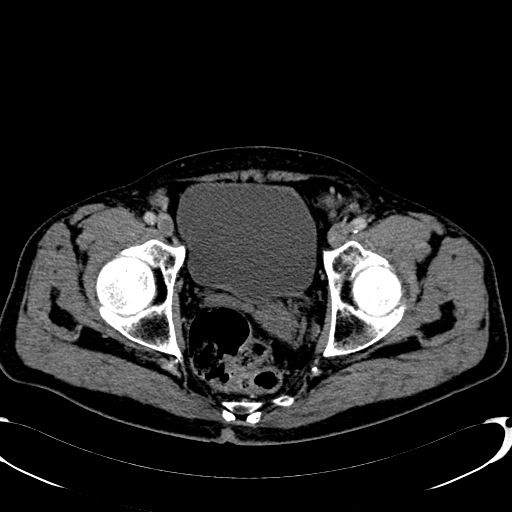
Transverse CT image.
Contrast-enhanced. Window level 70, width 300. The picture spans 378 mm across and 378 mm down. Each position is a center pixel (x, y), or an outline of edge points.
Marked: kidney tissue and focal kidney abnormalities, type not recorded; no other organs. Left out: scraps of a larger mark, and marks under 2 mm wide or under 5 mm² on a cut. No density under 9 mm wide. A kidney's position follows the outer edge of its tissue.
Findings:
The slice lies below the level of the kidneys, by about 12 cm; no kidney tissue is cut.